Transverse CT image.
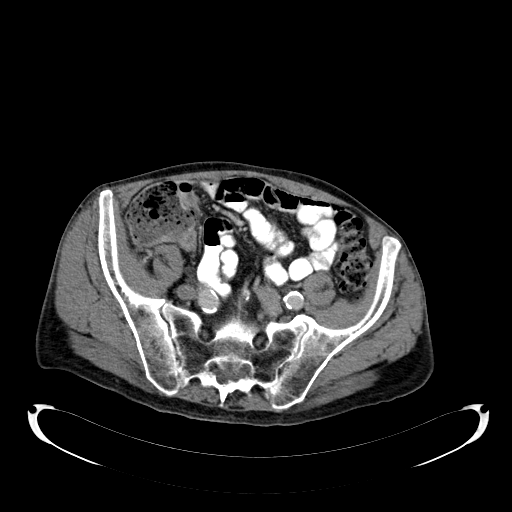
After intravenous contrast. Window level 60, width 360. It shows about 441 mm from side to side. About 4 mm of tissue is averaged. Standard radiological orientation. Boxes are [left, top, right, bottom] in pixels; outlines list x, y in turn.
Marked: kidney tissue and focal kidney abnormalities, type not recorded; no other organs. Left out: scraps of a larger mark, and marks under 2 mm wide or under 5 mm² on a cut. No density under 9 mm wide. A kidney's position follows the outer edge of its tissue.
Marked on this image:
This slice is roughly 4 cm below the level of the kidneys and shows no kidney.